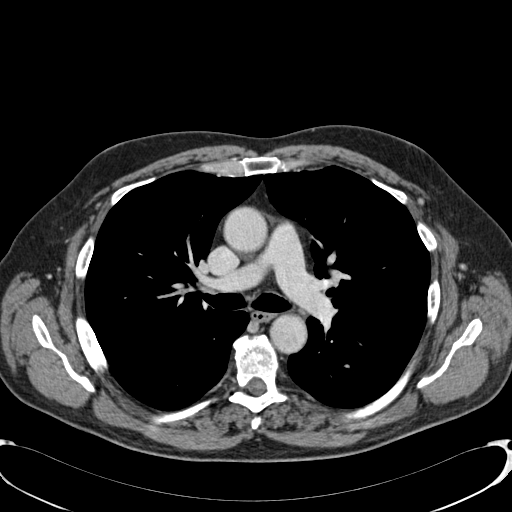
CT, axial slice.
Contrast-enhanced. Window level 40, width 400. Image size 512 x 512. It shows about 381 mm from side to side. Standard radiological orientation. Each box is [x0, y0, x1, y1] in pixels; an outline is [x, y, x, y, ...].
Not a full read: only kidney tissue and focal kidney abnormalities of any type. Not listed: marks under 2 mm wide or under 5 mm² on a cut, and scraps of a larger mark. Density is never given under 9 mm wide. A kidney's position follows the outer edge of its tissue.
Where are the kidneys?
This slice is roughly 18 cm above the level of the kidneys and shows no kidney.
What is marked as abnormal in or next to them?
None.